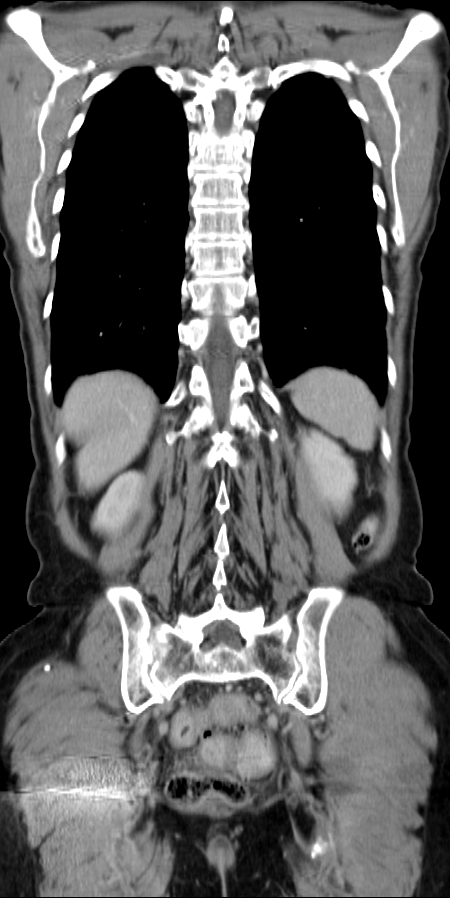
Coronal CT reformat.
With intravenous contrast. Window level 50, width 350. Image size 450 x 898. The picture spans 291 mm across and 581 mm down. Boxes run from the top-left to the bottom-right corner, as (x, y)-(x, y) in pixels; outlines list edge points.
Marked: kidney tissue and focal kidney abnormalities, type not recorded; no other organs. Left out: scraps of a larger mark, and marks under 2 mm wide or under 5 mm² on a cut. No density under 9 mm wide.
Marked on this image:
Right kidney tissue: outline (127, 472) (137, 472) (141, 475) (142, 488) (138, 496) (139, 501) (127, 522) (117, 533) (103, 534) (94, 529) (93, 527) (92, 522) (95, 511) (112, 483) (121, 474). Left kidney tissue: outline (309, 431) (319, 431) (329, 439) (334, 441) (342, 449) (354, 469) (353, 487) (350, 503) (347, 510) (332, 513) (328, 510) (325, 505) (325, 502) (318, 490) (308, 467) (300, 442) (303, 434) (306, 434).
No focal abnormality is marked in either kidney on this image.